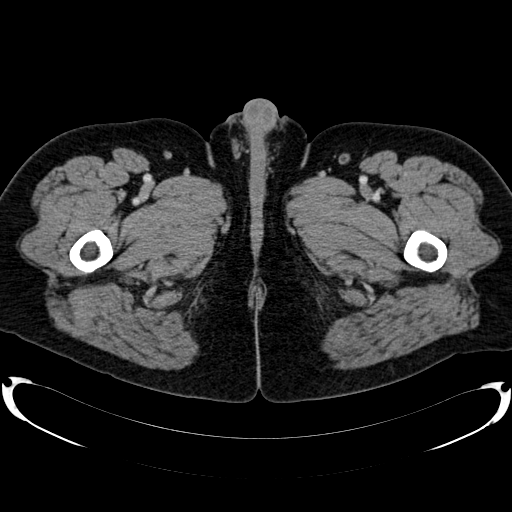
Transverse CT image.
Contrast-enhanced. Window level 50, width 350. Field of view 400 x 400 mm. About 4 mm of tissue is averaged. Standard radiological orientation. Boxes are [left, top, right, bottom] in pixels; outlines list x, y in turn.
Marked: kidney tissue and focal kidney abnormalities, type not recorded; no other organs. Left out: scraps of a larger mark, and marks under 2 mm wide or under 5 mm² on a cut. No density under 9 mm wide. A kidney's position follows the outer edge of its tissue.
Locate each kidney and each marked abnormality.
No kidney is on this slice, which lies about 27 cm below the level of the kidneys.